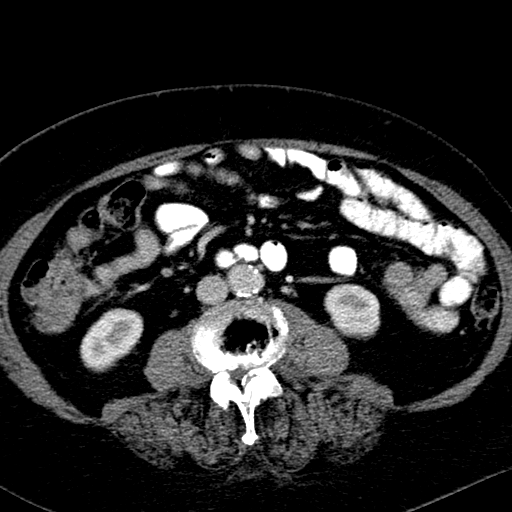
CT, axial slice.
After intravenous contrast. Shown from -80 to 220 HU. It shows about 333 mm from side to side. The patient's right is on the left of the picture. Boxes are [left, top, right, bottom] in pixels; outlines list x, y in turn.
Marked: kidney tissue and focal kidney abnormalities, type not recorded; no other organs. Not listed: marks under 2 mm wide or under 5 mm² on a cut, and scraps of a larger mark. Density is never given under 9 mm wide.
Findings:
The right renal parenchyma is at [79, 307, 145, 373], cut through its lower pole. Left kidney [324, 282, 382, 339], cut through its lower pole.
No focal abnormality is marked in either kidney on this image.